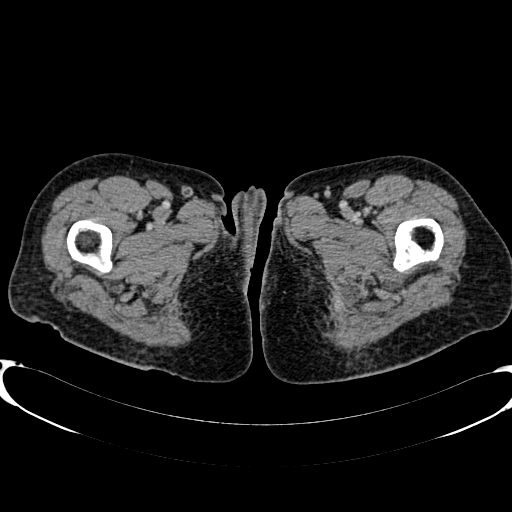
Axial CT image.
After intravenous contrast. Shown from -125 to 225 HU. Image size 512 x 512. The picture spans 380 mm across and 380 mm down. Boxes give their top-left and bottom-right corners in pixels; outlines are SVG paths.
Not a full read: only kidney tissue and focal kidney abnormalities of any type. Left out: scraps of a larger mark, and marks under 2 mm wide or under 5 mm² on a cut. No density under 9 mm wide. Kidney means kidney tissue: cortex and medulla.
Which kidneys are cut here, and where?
No kidney is on this slice, which lies about 22 cm below the level of the kidneys.
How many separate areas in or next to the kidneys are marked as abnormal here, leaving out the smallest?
None.